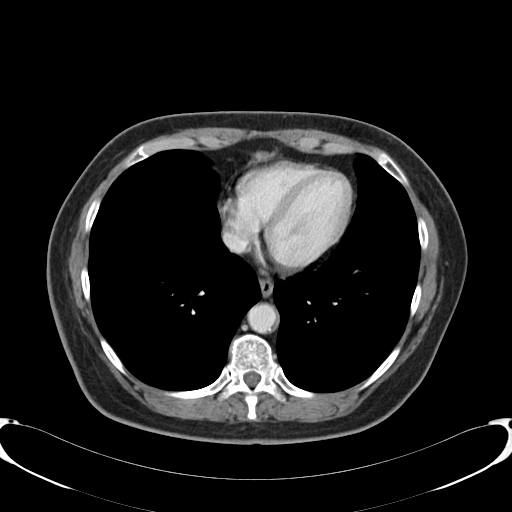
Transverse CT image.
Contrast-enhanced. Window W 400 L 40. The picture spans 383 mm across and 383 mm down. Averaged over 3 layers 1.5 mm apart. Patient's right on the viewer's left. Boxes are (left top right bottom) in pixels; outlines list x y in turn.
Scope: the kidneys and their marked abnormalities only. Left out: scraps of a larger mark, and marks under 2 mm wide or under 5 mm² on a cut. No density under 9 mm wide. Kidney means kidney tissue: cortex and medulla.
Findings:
The slice lies above the level of the kidneys, by roughly 8 cm; no kidney tissue is cut.